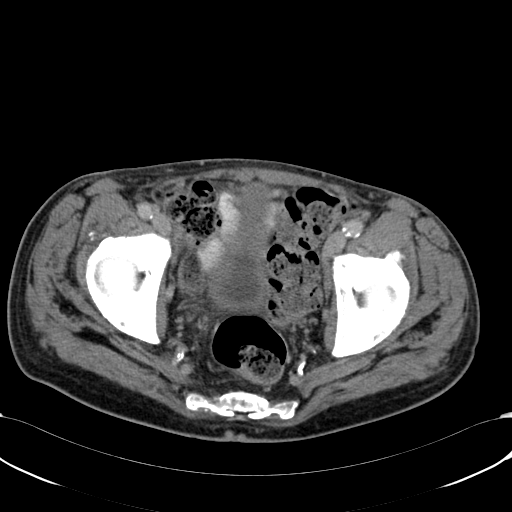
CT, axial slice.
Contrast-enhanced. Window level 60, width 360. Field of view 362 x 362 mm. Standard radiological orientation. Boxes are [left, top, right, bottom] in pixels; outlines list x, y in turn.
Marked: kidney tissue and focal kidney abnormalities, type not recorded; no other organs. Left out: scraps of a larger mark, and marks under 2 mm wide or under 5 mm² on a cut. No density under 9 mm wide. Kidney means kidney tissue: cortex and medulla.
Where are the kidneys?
No kidney is on this slice, which lies roughly 13 cm below the level of the kidneys.
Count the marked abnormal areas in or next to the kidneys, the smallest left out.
None.